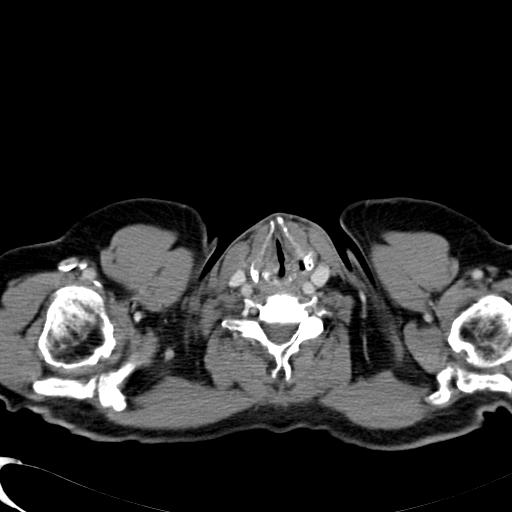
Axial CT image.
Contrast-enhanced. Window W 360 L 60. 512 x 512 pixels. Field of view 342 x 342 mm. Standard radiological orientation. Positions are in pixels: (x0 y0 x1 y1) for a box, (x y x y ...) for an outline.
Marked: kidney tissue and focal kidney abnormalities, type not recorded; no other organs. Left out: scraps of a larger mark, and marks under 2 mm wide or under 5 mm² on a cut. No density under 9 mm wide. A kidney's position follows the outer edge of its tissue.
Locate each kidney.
The slice lies above the level of the kidneys, by roughly 30 cm; no kidney tissue is cut.
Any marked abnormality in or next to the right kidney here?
No.
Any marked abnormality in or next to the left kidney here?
No.